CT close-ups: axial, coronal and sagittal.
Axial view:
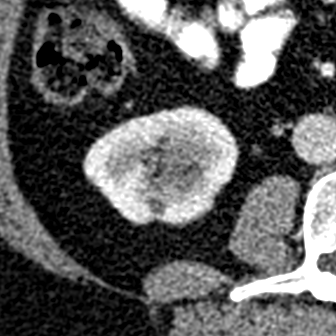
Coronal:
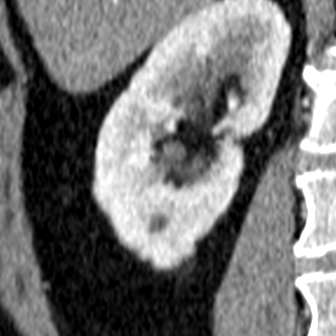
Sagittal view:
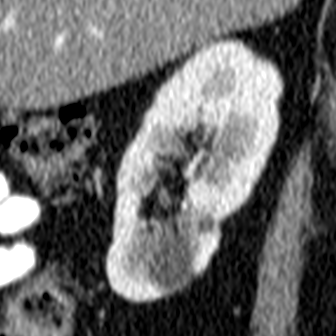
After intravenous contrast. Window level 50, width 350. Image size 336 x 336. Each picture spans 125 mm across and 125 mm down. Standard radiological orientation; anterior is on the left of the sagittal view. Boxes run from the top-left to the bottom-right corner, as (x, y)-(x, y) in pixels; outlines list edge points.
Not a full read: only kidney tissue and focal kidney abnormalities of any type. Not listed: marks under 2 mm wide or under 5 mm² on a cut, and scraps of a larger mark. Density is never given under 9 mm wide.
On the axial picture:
The right renal parenchyma is at (83, 106)-(239, 227), at the level of its lower pole.
The right kidney has a lesion of 8 x 6 mm, posterior part, at (145, 196)-(168, 217). Lesion of the right kidney, at (164, 156)-(203, 186); only its edge is cut here.
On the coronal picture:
Right kidney tissue: (91, 0)-(293, 272).
Lesion of the right kidney, lower pole, 8 x 6 mm, at (146, 215)-(169, 236).
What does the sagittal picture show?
Right kidney tissue: outline (216, 43) (243, 44) (253, 53) (256, 59) (267, 61) (279, 73) (282, 81) (282, 90) (278, 100) (278, 131) (276, 138) (268, 152) (266, 163) (263, 169) (256, 176) (254, 186) (245, 199) (245, 203) (240, 205) (233, 213) (219, 224) (218, 226) (220, 229) (220, 237) (214, 252) (198, 274) (193, 275) (193, 263) (199, 248) (191, 244) (184, 234) (174, 230) (162, 230) (156, 233) (146, 233) (142, 235) (148, 238) (149, 242) (155, 247) (149, 255) (151, 264) (148, 272) (153, 284) (163, 291) (162, 295) (153, 302) (130, 302) (115, 290) (111, 280) (107, 276) (106, 270) (109, 249) (116, 234) (118, 181) (121, 165) (126, 150) (131, 142) (137, 137) (147, 110) (154, 105) (154, 101) (166, 80) (173, 75) (185, 61) (193, 58) (198, 51) (210, 44).
26 x 22 mm lesion of the right kidney, lower pole, at (140, 228)-(201, 300). The right kidney has a lesion of 8 x 6 mm, posterior lower pole, at (196, 215)-(217, 238).
Axial (145, 196)-(168, 217), coronal (146, 215)-(169, 236) and sagittal (196, 215)-(217, 238) show the same lesion: right kidney, posterior lower pole, 7 x 6 x 7 mm (transverse x AP x craniocaudal).